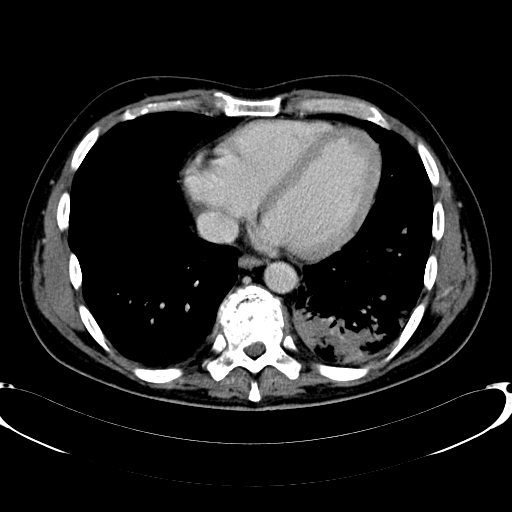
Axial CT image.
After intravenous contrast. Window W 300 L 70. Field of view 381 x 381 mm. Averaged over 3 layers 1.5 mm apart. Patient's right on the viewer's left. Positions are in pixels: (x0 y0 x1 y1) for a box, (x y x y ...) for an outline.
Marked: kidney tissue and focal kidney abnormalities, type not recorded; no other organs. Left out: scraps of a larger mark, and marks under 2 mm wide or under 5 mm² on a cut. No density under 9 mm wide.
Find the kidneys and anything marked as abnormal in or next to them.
This slice is roughly 7 cm above the level of the kidneys and shows no kidney.